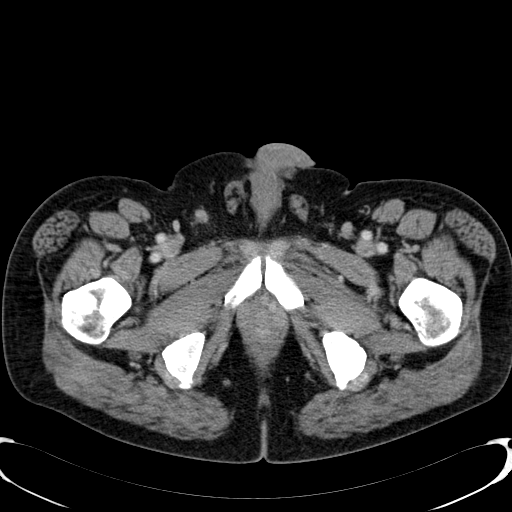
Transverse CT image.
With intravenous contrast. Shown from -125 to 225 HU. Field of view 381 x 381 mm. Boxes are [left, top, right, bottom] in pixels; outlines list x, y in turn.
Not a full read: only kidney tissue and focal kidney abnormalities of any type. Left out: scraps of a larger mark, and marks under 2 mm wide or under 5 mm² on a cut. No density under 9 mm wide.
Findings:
The slice lies below the level of the kidneys, by about 21 cm; no kidney tissue is cut.